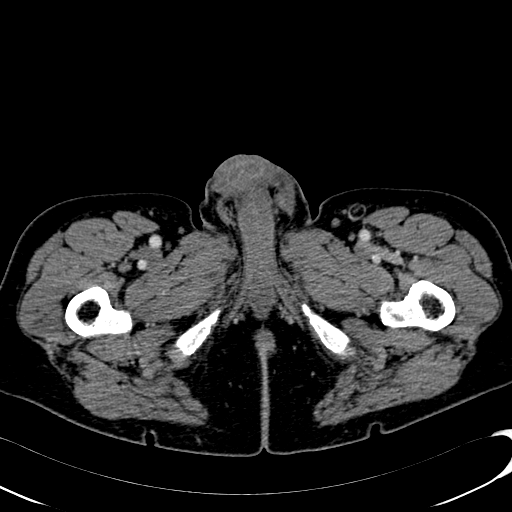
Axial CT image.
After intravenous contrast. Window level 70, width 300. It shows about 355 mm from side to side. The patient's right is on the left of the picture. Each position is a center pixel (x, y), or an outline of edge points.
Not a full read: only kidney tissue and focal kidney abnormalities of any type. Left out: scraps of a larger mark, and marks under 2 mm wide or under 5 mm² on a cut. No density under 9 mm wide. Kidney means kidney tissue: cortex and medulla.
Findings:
No kidney is on this slice, which lies about 23 cm below the level of the kidneys.